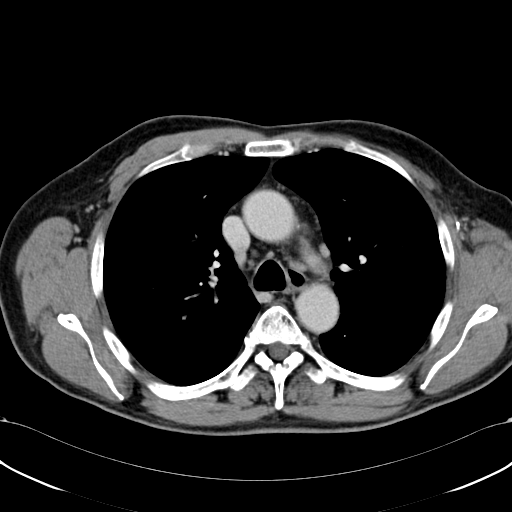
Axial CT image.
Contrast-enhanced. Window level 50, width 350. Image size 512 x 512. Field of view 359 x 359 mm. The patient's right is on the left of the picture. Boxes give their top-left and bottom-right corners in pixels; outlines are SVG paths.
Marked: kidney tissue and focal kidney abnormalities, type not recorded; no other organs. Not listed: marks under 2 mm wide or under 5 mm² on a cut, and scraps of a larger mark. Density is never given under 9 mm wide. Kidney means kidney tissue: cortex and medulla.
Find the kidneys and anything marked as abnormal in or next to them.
This slice is about 20 cm above the level of the kidneys and shows no kidney.